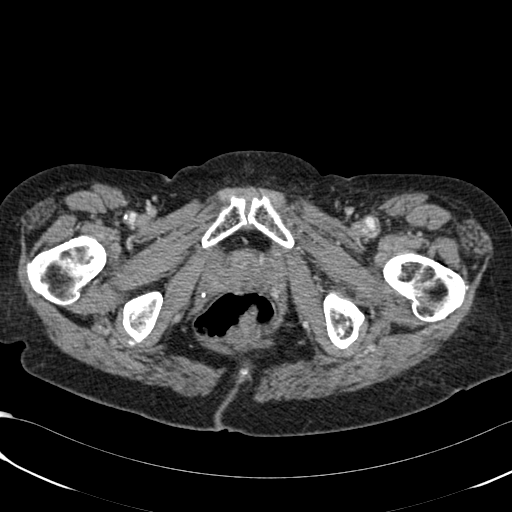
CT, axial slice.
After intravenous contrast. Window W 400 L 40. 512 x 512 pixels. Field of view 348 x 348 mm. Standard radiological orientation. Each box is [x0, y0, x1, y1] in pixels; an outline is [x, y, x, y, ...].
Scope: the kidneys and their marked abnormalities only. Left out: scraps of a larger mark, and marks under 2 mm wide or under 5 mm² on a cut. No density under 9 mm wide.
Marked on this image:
No kidney is on this slice, which lies about 18 cm below the level of the kidneys.